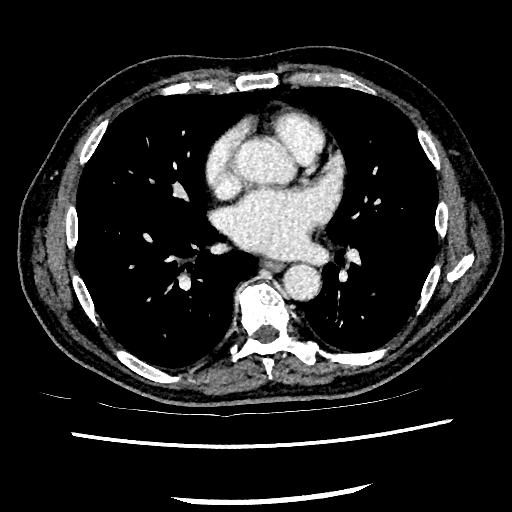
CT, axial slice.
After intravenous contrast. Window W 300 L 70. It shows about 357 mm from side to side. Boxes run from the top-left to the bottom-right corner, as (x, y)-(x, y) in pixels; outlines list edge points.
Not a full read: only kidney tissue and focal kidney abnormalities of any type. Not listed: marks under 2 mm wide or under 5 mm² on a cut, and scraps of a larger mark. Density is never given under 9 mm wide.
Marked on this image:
No kidney is on this slice, which lies roughly 11 cm above the level of the kidneys.